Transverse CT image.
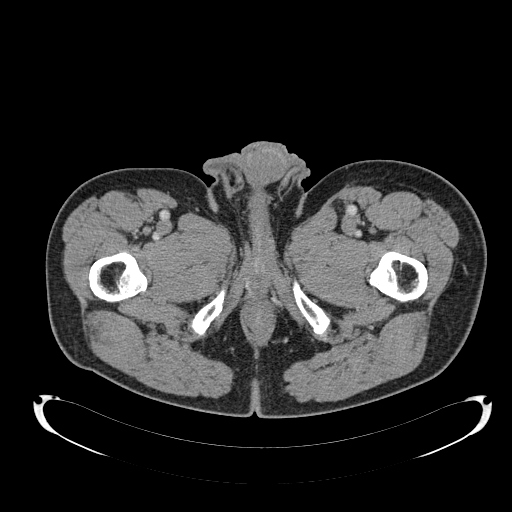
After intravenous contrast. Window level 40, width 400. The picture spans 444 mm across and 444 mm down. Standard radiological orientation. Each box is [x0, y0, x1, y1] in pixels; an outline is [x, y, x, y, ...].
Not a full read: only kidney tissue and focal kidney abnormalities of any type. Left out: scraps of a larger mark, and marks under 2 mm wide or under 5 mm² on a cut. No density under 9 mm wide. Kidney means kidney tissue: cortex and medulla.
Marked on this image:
The slice lies below the level of the kidneys, by roughly 24 cm; no kidney tissue is cut.